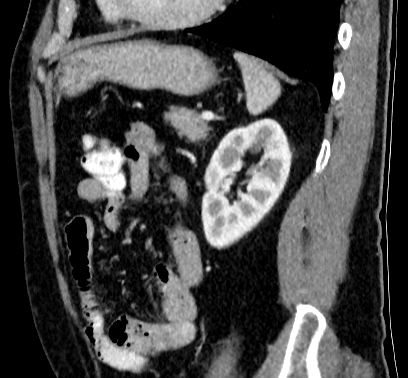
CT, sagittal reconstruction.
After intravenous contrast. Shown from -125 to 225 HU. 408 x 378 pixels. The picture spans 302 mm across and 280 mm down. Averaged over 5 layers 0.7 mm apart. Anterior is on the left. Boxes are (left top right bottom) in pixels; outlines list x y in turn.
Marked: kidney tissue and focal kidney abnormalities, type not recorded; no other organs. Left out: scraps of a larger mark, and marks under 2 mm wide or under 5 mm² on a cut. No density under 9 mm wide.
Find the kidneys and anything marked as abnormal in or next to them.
Left kidney (200 116 294 250).
The left kidney shows no marked abnormality here.